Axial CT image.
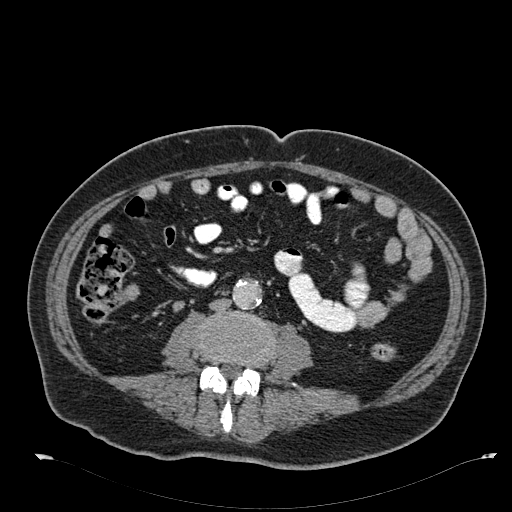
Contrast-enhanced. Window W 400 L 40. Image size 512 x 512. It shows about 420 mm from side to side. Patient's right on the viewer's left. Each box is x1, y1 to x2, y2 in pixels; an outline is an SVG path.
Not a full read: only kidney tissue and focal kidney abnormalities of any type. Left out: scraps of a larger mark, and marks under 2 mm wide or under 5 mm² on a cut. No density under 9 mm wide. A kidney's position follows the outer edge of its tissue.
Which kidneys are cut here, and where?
No kidney is on this slice, which lies less than 3 cm below the level of the kidneys.
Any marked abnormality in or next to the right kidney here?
No.
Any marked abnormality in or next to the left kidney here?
No.